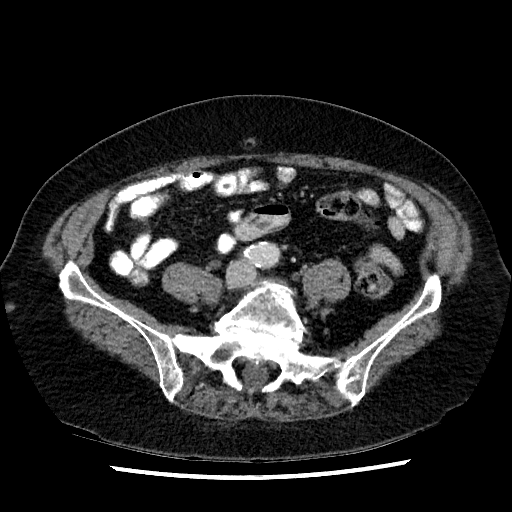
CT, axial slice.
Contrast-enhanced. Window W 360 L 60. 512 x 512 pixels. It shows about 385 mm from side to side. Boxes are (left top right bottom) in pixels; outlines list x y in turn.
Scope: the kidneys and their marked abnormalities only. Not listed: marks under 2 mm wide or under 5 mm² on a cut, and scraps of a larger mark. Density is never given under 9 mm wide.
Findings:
No kidney is on this slice, which lies roughly 6 cm below the level of the kidneys.